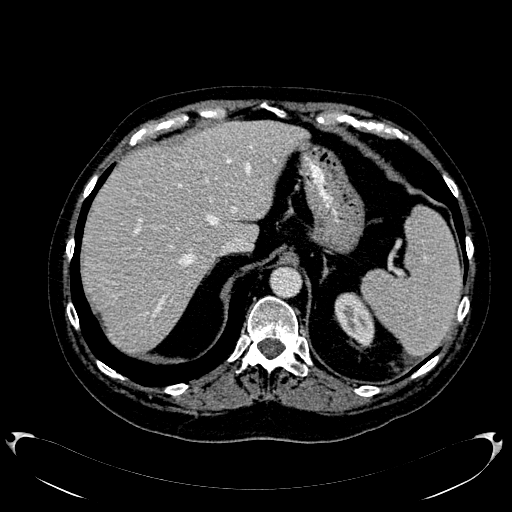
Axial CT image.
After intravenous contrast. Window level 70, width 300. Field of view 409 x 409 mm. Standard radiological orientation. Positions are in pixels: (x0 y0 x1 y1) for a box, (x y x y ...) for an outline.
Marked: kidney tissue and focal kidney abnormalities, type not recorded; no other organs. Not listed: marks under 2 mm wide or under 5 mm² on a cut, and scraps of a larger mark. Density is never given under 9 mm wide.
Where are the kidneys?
The right kidney is not seen on this cut. The left renal parenchyma is at (333 291 376 349).
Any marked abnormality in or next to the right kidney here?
No.
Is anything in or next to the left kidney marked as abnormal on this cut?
No. No focal abnormality is marked in the left kidney on this image.